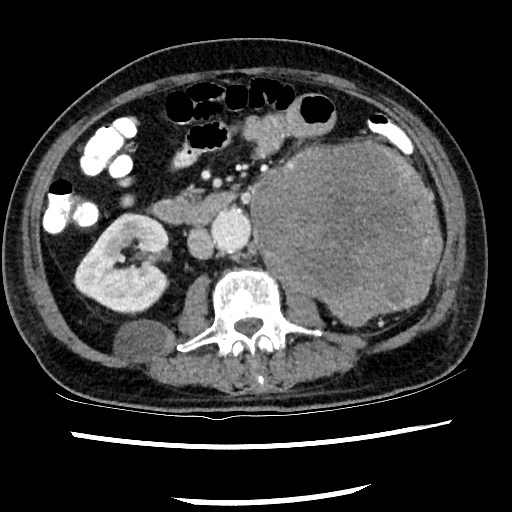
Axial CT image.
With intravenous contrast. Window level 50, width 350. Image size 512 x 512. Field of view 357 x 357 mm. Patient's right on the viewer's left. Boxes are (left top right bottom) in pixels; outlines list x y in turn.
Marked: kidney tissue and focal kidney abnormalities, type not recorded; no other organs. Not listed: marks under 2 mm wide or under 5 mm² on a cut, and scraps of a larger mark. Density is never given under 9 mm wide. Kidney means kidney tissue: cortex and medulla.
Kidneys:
Right kidney tissue: outline (125 215 141 215 142 217 153 219 161 225 163 230 166 232 166 236 168 237 168 248 166 250 157 252 155 254 154 252 145 250 141 247 141 242 138 240 134 240 128 247 124 248 120 252 120 253 125 257 125 260 116 263 115 267 117 270 125 270 126 268 131 267 140 268 143 262 150 261 151 257 156 255 156 260 152 264 155 265 165 275 166 279 168 280 168 287 166 288 165 293 161 296 161 298 155 304 153 304 148 310 139 311 138 313 122 313 121 311 113 311 111 308 106 307 105 305 100 304 98 301 93 300 91 297 87 297 81 291 79 291 75 283 76 272 80 262 95 246 96 242 102 236 103 232 113 222 117 221 119 218 124 217). No left kidney tissue is outlined on this cut, only the lesion.
The left kidney has a lesion of 140 x 123 mm, outline (369 140 375 140 403 154 418 171 438 217 441 230 441 243 441 244 443 241 443 246 441 247 440 255 426 289 424 299 418 306 403 309 402 311 392 313 378 313 367 320 365 321 367 323 363 324 365 326 353 327 343 322 328 304 322 301 318 301 307 295 298 293 283 285 272 271 270 265 265 260 262 254 253 222 251 205 254 192 261 180 266 175 279 168 299 150 311 145 323 145 334 143 347 145); mean about 50 HU.
No focal abnormality is marked in the right kidney on this image.